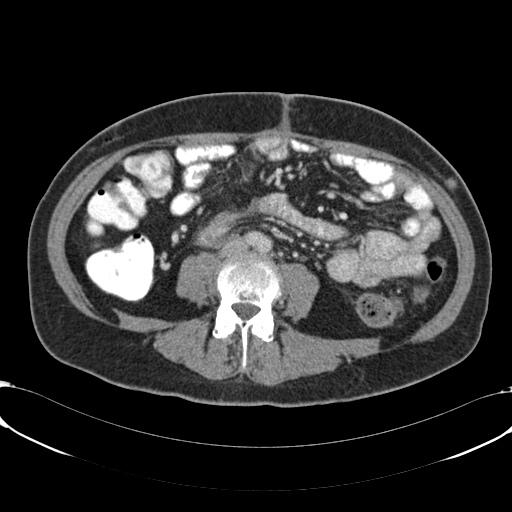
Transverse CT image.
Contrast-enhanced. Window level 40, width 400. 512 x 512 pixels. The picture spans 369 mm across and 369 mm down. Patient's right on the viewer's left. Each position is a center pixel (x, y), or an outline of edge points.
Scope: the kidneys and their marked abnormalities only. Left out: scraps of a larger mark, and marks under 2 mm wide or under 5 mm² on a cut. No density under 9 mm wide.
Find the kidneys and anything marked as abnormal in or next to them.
No kidney is on this slice, which lies less than 3 cm below the level of the kidneys.